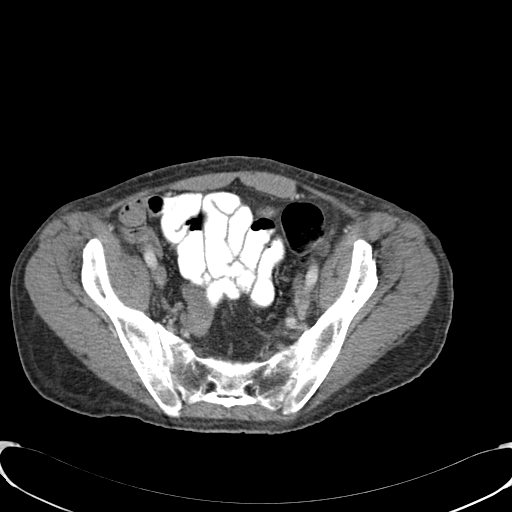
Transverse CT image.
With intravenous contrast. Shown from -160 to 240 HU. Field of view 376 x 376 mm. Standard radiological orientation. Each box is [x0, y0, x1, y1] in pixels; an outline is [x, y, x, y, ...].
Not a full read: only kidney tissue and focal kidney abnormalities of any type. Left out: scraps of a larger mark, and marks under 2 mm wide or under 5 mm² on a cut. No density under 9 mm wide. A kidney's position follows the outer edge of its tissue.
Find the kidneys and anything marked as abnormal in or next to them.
No kidney is on this slice, which lies roughly 10 cm below the level of the kidneys.